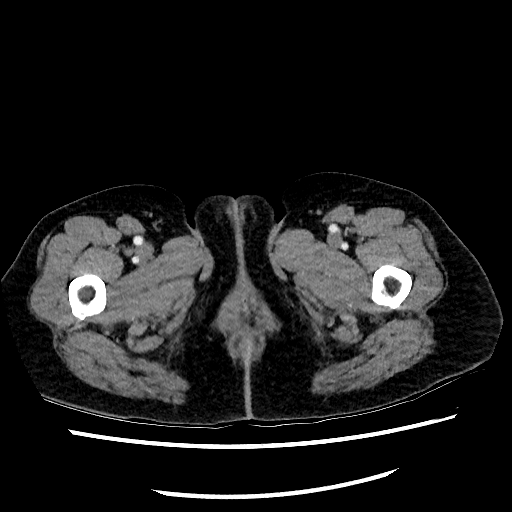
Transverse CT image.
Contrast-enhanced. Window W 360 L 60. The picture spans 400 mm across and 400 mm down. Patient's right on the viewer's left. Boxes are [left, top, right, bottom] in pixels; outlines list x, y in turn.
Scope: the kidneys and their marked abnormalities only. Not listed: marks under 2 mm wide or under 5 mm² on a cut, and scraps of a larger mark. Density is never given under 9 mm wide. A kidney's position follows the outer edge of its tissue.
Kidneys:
No kidney is on this slice, which lies about 21 cm below the level of the kidneys.